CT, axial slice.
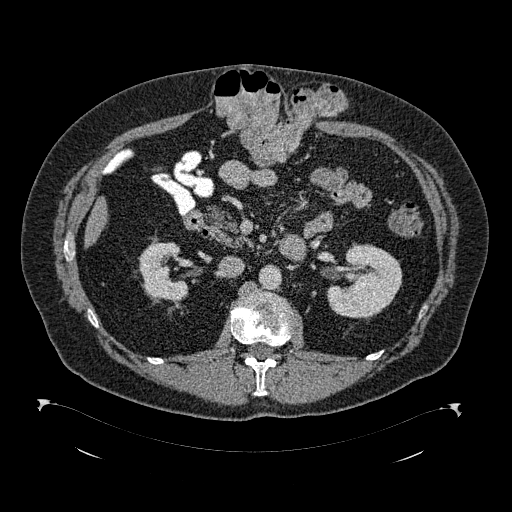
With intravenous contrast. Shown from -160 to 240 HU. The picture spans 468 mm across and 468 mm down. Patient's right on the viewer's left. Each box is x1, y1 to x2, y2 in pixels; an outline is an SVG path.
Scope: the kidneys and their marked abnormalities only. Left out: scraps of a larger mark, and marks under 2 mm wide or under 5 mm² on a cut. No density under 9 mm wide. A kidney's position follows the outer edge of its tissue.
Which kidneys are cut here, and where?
Right kidney tissue: outline M156 243H173L179 248V254L175 257L163 259L160 262L169 270L168 277L171 281L187 283L188 294L182 299L169 301L157 298L153 297L145 290L144 279L139 269L140 257L147 248Z; the slice crosses its mid portion. Left kidney tissue: outline M356 245L376 246L387 251L395 258L402 269V283L399 287L394 300L386 309L368 318H349L340 315L334 312L327 302V289L330 286H338L343 290L355 282V276L364 274L366 272V270L364 268H366V267L355 266L347 263L346 261L347 250L350 247Z, cut through its mid portion.
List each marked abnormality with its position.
No abnormality is recorded in either kidney on this cut.